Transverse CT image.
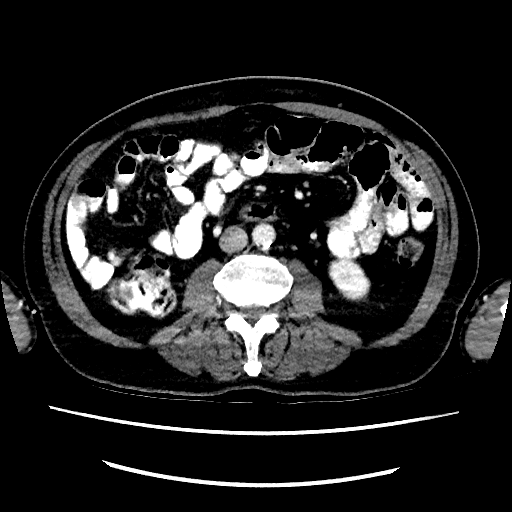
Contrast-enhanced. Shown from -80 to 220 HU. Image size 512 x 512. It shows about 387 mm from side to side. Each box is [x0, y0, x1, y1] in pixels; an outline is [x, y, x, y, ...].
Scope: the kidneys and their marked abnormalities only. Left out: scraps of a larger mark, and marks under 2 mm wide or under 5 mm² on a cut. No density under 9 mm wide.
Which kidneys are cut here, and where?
No right kidney on this image. Left kidney tissue: outline [339, 259, 347, 259, 348, 261, 356, 262, 363, 270, 369, 282, 368, 290, 363, 296, 360, 296, 359, 298, 351, 298, 350, 296, 344, 294, 333, 282, 331, 277, 331, 272, 329, 271, 329, 266, 333, 261, 338, 261], at the level of its lower pole.
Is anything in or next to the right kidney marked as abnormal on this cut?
No.
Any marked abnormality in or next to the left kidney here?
No. The left kidney shows no marked focal abnormality here.